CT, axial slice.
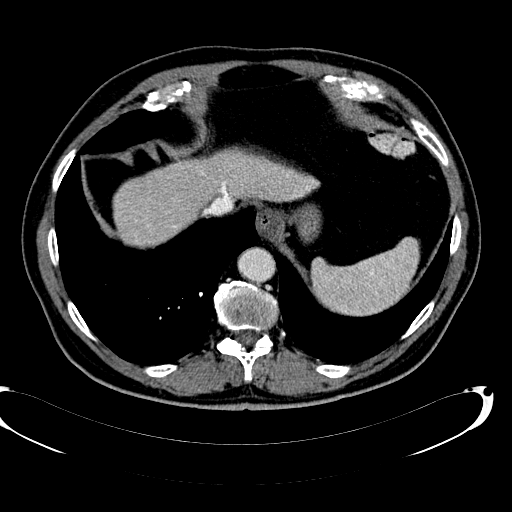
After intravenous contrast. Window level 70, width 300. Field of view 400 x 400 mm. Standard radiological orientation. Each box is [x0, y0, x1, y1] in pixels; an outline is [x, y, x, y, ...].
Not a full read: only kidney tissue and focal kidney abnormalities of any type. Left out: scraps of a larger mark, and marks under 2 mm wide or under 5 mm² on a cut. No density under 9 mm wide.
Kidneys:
No kidney is on this slice, which lies about 6 cm above the level of the kidney.